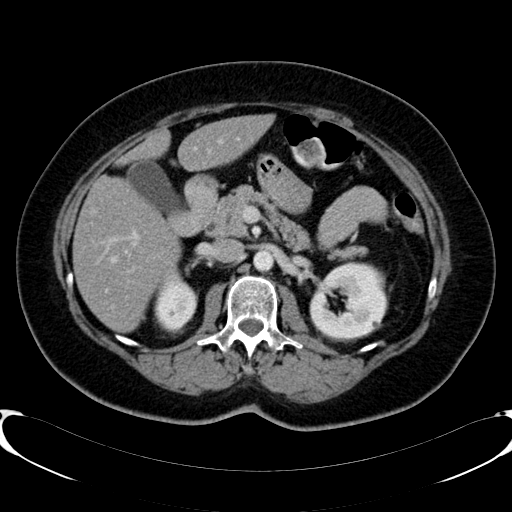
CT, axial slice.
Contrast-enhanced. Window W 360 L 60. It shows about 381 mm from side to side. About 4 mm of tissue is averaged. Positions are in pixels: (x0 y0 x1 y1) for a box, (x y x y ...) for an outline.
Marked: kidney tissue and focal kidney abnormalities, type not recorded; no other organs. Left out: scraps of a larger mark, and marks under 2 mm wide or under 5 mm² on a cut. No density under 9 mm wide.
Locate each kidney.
Right kidney tissue: outline (173 273 179 273 180 280 194 292 196 297 194 314 187 323 179 329 168 329 163 324 161 324 159 318 157 317 156 308 160 294 163 291 165 284 167 283 167 281). Left kidney tissue: outline (346 264 369 265 376 269 381 276 383 282 384 293 386 298 386 311 380 323 376 321 373 323 373 326 376 330 369 333 368 335 365 335 361 338 355 338 352 339 355 341 335 342 330 338 327 338 329 336 322 332 313 323 311 317 311 302 324 279 334 269).
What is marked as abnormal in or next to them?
Focal lesion of the left kidney, posterolateral part, 0.5 x 0.5 cm, at (372 320 380 329).